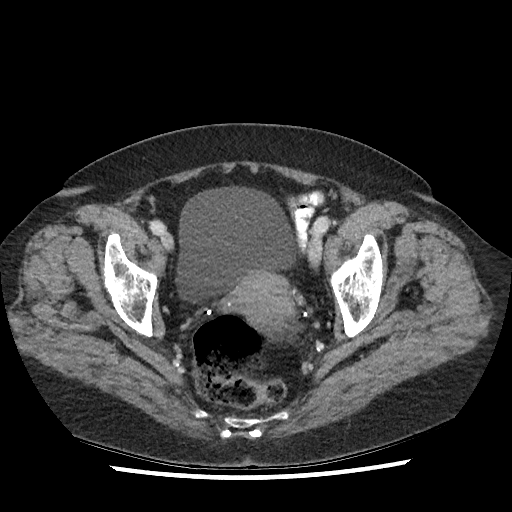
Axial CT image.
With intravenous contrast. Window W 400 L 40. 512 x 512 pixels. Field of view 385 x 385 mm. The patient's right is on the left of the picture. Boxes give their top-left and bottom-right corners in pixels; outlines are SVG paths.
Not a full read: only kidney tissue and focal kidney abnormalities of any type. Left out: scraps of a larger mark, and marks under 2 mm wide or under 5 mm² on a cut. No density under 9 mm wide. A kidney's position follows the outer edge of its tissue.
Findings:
The slice lies below the level of the kidneys, by about 15 cm; no kidney tissue is cut.